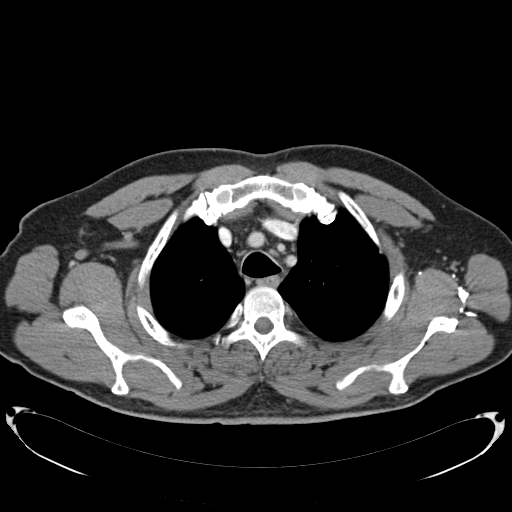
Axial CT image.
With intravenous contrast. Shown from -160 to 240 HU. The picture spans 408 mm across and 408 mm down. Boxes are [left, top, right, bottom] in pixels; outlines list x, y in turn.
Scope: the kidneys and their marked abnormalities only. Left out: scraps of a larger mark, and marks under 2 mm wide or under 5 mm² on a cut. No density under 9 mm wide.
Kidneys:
The slice lies above the level of the kidneys, by about 27 cm; no kidney tissue is cut.